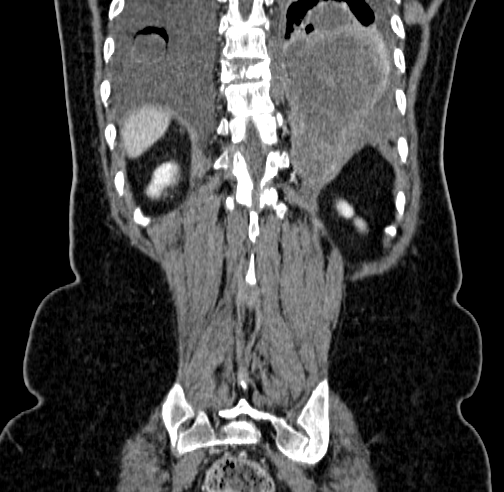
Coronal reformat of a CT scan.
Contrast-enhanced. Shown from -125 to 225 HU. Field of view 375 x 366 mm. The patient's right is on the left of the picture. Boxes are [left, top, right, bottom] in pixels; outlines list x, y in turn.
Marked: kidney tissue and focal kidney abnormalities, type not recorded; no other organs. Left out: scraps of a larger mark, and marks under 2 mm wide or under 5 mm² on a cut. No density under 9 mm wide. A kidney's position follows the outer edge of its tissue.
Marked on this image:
The right renal parenchyma is at [144, 161, 180, 198]. Left kidney tissue: in two parts, outline [336, 200, 344, 200, 347, 204, 349, 204, 351, 206, 351, 209, 353, 211, 353, 214, 350, 218, 347, 218, 343, 214, 339, 213, 339, 211, 336, 206, 337, 205] and [354, 216, 371, 234].
No focal abnormality is marked in either kidney on this image.